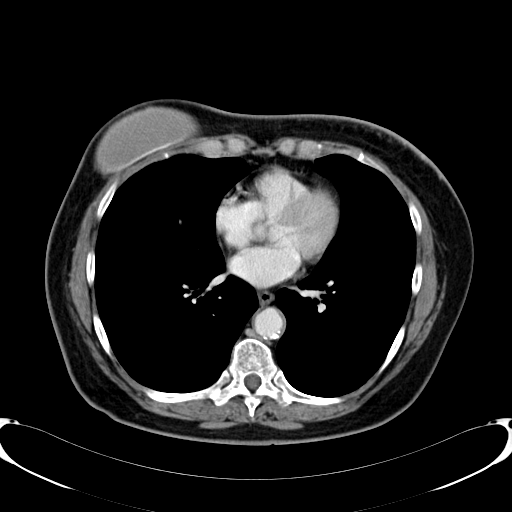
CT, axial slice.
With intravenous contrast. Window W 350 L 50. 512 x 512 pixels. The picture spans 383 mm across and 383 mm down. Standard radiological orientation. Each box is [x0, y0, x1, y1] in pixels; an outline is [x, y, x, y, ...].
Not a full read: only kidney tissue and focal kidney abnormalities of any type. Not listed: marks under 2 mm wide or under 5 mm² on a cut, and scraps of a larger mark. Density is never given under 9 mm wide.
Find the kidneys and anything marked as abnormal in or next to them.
No kidney is on this slice, which lies about 10 cm above the level of the kidneys.